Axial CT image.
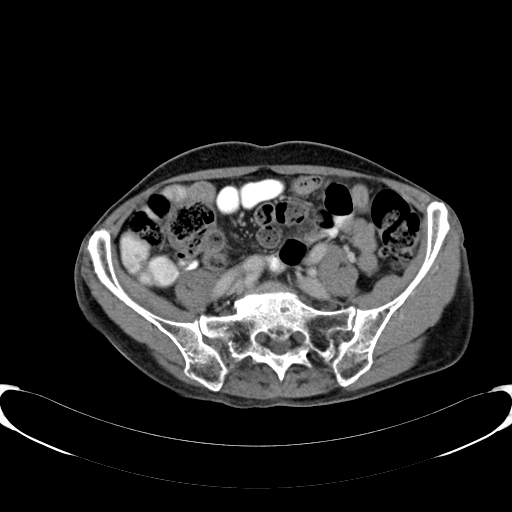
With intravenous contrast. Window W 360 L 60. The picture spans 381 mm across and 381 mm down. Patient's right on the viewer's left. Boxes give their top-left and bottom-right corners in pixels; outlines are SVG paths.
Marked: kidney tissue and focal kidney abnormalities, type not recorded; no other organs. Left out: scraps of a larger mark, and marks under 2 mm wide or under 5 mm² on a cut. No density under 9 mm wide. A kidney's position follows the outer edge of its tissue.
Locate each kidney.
The slice lies below the level of the kidneys, by about 4 cm; no kidney tissue is cut.
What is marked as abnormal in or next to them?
None.